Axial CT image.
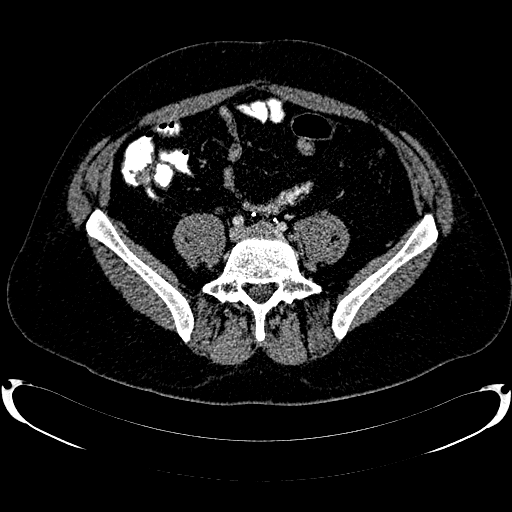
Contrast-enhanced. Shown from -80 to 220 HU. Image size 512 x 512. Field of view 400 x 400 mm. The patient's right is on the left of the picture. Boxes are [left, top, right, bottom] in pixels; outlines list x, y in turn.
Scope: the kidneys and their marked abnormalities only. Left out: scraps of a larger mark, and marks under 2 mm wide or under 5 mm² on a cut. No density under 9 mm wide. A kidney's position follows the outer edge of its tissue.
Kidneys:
No kidney is on this slice, which lies about 6 cm below the level of the kidneys.